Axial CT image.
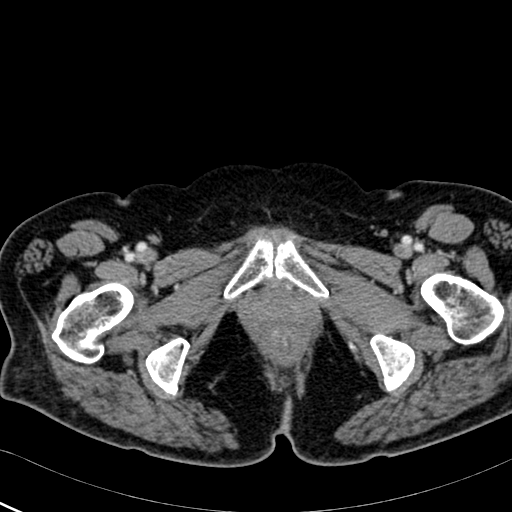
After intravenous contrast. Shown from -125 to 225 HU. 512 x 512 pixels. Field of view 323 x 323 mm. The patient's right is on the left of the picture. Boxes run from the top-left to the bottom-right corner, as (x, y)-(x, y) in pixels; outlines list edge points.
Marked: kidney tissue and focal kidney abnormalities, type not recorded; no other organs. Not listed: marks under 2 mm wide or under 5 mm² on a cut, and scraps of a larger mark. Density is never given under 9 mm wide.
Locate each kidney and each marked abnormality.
The slice lies below the level of the kidneys, by about 19 cm; no kidney tissue is cut.